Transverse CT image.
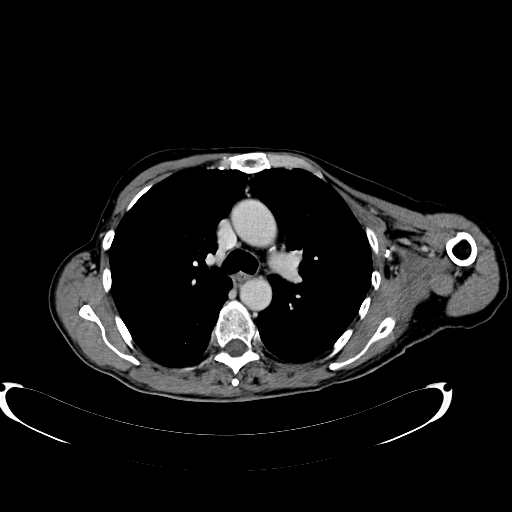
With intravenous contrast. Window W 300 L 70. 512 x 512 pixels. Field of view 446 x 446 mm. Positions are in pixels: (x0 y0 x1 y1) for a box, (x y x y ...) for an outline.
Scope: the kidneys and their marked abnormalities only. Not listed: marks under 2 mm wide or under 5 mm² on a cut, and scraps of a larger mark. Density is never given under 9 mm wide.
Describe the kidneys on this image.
No kidney is on this slice, which lies roughly 19 cm above the level of the kidneys.